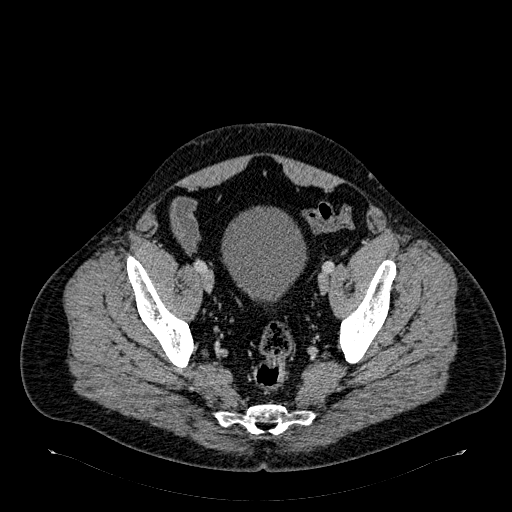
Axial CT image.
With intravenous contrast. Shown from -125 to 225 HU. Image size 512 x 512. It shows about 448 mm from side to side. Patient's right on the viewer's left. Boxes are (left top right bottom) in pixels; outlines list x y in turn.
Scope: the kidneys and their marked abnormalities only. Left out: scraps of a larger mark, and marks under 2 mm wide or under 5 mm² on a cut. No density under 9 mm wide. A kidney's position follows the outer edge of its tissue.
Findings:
This slice is roughly 15 cm below the level of the kidneys and shows no kidney.